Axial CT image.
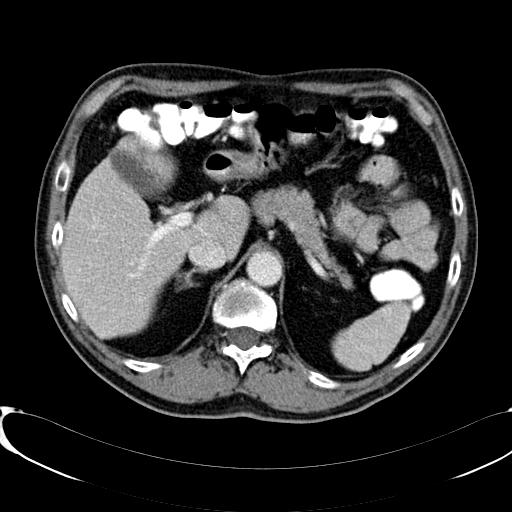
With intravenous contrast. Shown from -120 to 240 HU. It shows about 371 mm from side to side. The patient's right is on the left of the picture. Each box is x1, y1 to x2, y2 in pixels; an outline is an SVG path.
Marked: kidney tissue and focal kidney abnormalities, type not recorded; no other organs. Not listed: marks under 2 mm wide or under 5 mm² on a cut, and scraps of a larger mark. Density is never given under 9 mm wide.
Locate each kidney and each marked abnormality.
The slice lies above the level of the kidneys, by less than 3 cm; no kidney tissue is cut.